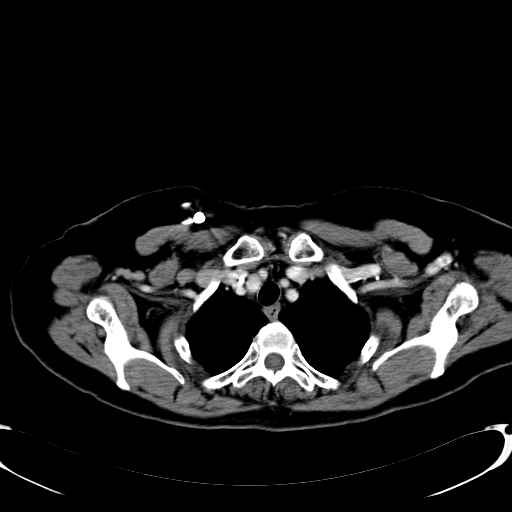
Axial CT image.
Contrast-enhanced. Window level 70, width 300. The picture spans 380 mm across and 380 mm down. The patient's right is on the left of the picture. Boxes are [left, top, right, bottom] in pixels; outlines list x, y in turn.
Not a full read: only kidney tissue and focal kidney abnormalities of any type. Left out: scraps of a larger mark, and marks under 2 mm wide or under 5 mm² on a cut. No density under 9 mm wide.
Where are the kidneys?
This slice is about 23 cm above the level of the kidneys and shows no kidney.
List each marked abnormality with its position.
None.